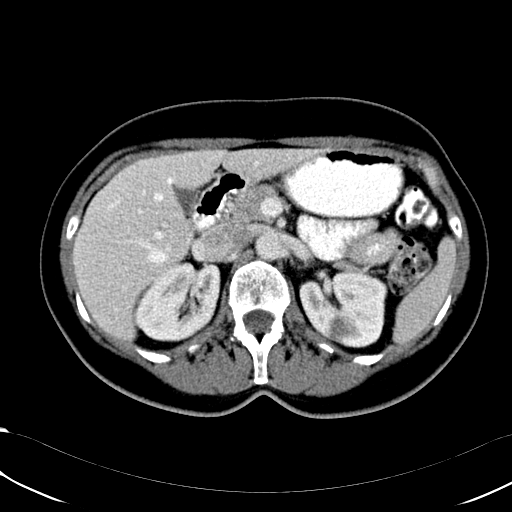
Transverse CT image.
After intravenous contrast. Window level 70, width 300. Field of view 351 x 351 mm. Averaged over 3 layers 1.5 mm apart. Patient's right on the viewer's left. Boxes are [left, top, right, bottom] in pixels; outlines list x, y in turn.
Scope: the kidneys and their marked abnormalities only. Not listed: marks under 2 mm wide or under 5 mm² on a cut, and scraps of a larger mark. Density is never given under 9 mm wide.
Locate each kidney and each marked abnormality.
The right renal parenchyma is at [134, 262, 222, 343]. Left kidney tissue: outline [338, 273, 357, 273, 360, 275, 365, 275, 377, 279, 385, 285, 386, 298, 384, 302, 384, 323, 380, 338, 375, 344, 371, 344, 361, 348, 346, 346, 339, 343, 338, 340, 341, 337, 343, 326, 341, 320, 338, 317, 335, 318, 331, 322, 329, 329, 329, 337, 324, 336, 317, 331, 307, 320, 305, 312, 300, 302, 299, 291, 302, 285, 309, 281, 318, 283, 328, 302, 337, 309, 340, 311, 341, 310, 342, 304, 335, 298, 335, 294, 333, 291, 333, 280, 335, 275].
Focal lesion of the left kidney, posteromedial part, 16 x 10 mm, at [328, 316, 344, 341]; attenuation near 60 HU, darker than the nearby kidney tissue (about 145 HU).
The right kidney shows no marked focal lesion here.